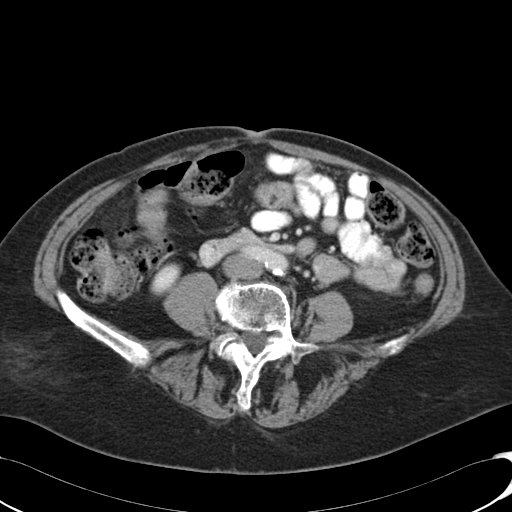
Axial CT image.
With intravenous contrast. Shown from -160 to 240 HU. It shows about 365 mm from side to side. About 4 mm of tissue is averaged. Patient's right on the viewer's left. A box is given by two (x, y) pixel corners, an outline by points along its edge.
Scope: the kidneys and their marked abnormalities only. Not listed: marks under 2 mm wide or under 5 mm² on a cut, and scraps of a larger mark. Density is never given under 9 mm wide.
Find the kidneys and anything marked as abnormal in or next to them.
Right kidney tissue: (149, 262)-(183, 297); the slice crosses its lower pole. This cut lies at the very end of the left kidney.
No focal abnormality is marked in the right kidney on this image.